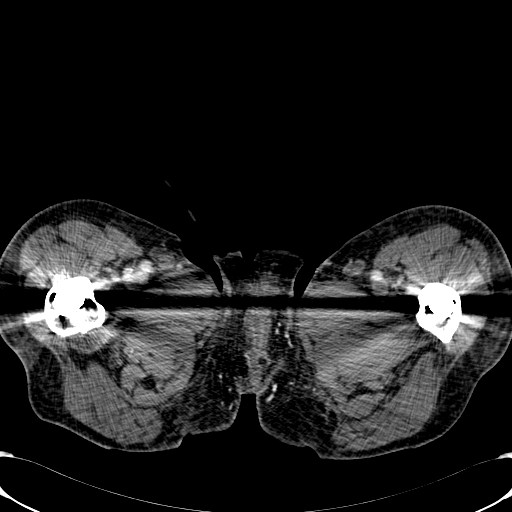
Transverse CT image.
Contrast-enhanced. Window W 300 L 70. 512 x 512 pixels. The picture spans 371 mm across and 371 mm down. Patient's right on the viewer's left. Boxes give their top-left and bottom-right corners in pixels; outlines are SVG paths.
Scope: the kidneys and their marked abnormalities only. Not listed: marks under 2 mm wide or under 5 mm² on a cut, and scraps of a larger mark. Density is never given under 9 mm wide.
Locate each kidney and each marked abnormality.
This slice is roughly 23 cm below the level of the kidneys and shows no kidney.